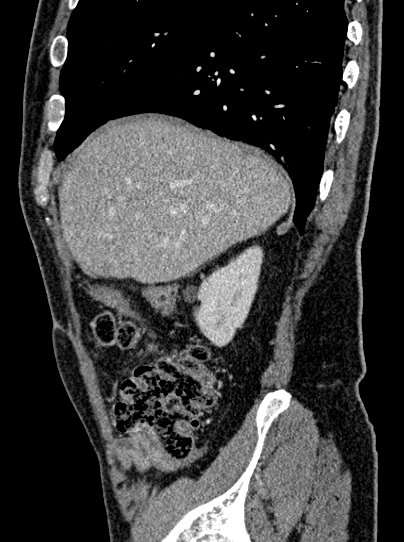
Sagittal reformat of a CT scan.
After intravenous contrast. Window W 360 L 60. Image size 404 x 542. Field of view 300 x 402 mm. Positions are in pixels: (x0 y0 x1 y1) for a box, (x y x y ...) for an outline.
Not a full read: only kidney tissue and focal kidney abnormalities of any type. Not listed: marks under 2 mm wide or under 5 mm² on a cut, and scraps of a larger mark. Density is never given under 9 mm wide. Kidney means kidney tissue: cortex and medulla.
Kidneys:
Right kidney (196 245 265 346).
Focal abnormality of the right kidney, anterior interpolar region, 1.3 x 1.1 cm, at (183 285 201 304); average density 10 HU, close to water in density, hypodense to the adjacent parenchyma (135 HU).